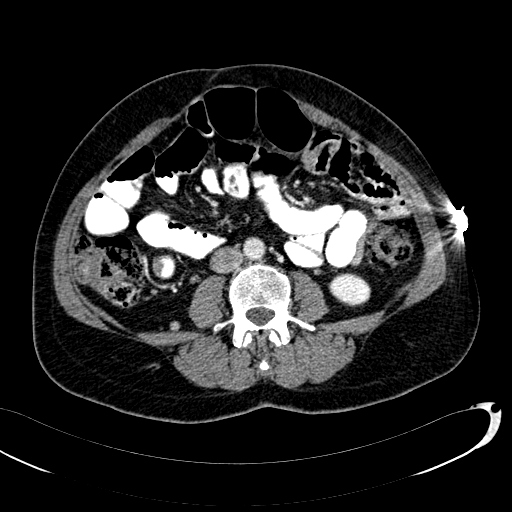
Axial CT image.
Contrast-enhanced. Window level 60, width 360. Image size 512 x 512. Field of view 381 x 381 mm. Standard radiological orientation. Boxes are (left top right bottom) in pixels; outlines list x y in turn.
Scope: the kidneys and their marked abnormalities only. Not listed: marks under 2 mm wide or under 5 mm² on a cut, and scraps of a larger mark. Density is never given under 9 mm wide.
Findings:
No right kidney on this image. The left renal parenchyma is at (329 272 372 307), cut through its lower pole.
No focal abnormality is recorded in the left kidney on this cut.